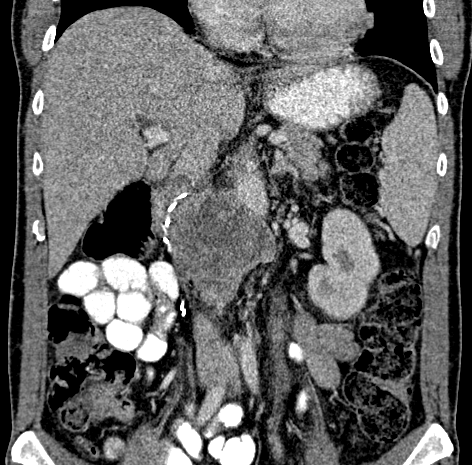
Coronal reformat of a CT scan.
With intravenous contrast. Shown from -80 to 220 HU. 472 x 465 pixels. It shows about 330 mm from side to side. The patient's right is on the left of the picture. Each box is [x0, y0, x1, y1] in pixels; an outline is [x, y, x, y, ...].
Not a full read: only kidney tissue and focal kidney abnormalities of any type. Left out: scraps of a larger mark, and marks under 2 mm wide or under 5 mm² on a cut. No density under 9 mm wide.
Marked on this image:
The right kidney is not seen on this cut. Left kidney [306, 207, 383, 321].
The left kidney shows no marked abnormality here.